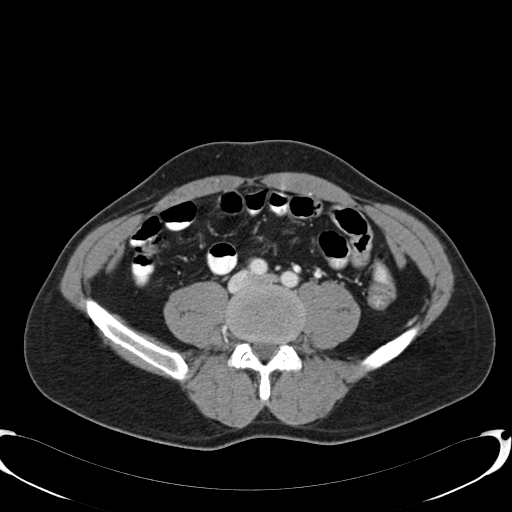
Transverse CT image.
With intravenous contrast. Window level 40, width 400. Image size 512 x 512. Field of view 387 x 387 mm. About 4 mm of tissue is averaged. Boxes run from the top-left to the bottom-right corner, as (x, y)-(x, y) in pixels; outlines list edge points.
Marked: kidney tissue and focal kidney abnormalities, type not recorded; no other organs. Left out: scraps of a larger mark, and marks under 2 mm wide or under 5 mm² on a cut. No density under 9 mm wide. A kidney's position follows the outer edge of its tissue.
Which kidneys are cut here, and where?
The slice lies below the level of the kidney, by roughly 7 cm; no kidney tissue is cut.
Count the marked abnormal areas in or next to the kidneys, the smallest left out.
None.